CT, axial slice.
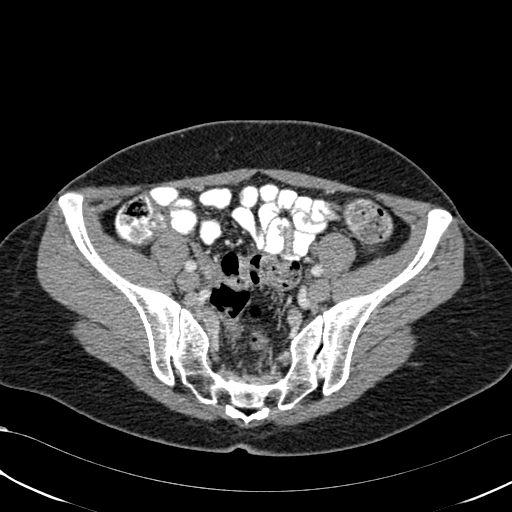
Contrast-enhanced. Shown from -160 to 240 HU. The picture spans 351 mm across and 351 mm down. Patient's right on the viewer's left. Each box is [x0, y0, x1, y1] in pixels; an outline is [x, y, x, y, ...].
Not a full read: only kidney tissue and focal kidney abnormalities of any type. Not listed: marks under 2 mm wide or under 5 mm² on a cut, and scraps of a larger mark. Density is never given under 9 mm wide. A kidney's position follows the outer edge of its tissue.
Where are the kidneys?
The slice lies below the level of the kidneys, by roughly 9 cm; no kidney tissue is cut.
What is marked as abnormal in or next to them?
None.